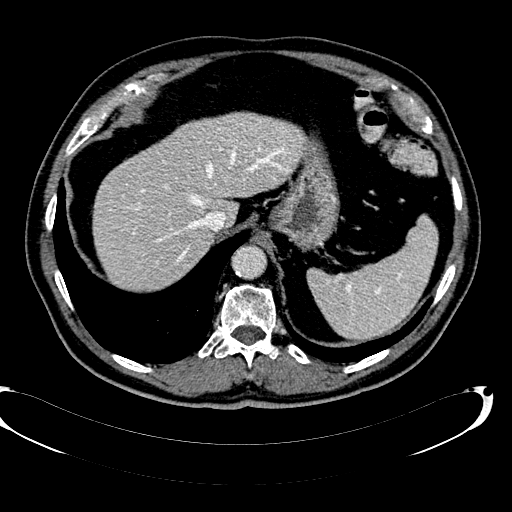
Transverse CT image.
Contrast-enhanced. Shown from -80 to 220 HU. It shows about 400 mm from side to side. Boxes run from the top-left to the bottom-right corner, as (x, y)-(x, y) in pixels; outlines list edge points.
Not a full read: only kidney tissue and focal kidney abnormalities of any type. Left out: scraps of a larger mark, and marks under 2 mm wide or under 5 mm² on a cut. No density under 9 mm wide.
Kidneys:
No kidney is on this slice, which lies about 4 cm above the level of the kidney.